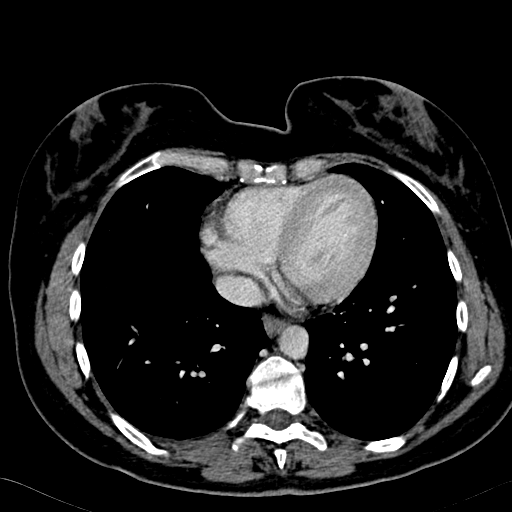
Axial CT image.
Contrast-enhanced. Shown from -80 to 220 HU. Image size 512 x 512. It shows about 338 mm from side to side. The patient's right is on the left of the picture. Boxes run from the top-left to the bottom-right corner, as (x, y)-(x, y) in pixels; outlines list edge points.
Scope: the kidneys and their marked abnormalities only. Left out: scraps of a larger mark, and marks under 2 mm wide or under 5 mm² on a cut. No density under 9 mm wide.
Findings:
The slice lies above the level of the kidneys, by about 6 cm; no kidney tissue is cut.